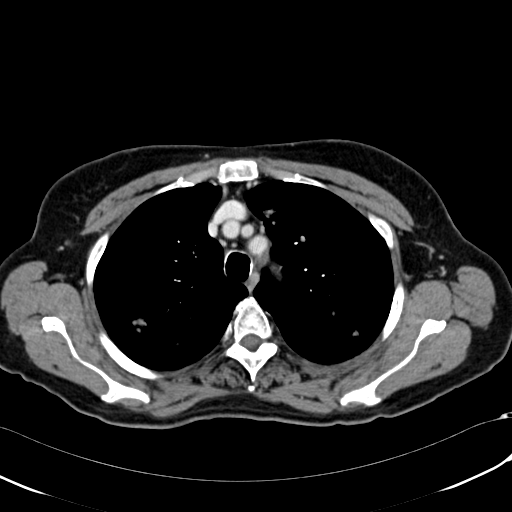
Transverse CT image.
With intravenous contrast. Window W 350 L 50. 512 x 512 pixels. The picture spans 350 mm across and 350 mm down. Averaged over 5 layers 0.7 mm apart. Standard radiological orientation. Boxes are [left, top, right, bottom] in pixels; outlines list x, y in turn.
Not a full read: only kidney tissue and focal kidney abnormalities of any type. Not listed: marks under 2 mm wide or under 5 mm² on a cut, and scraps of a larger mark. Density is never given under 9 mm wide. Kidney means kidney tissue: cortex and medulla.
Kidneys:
The slice lies above the level of the kidneys, by about 21 cm; no kidney tissue is cut.